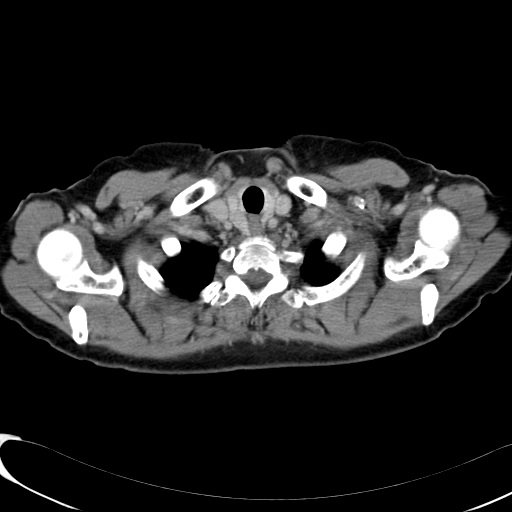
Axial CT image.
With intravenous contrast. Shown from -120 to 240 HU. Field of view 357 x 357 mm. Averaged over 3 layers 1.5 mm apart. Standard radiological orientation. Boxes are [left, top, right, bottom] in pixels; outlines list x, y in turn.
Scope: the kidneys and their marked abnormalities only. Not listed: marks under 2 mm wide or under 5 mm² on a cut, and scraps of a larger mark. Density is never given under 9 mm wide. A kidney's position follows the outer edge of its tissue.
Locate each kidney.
This slice is roughly 25 cm above the level of the kidneys and shows no kidney.
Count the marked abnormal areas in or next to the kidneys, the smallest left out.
None.